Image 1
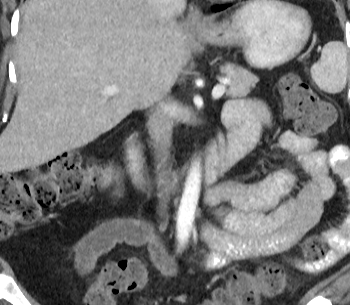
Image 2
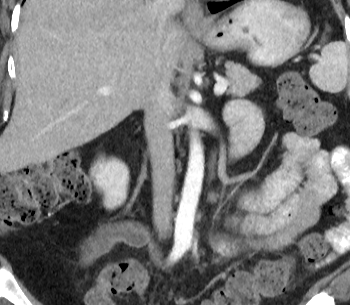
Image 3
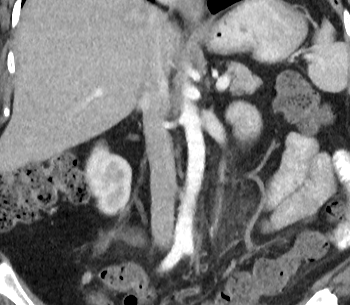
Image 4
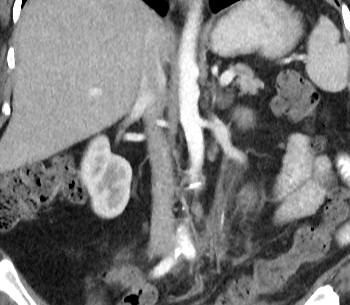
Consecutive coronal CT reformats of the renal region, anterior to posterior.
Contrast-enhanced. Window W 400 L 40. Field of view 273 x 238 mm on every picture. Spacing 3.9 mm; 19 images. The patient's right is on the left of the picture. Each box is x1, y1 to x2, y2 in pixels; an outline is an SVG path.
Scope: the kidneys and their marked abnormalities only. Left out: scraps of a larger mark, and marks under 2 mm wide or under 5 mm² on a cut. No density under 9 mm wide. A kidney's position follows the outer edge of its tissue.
The right kidney comes into view on image 2. No lesion is marked on images 1 to 4.
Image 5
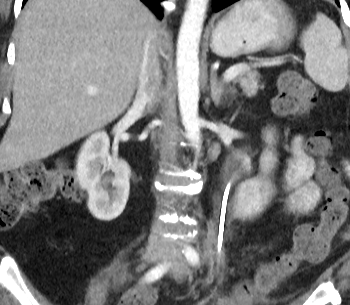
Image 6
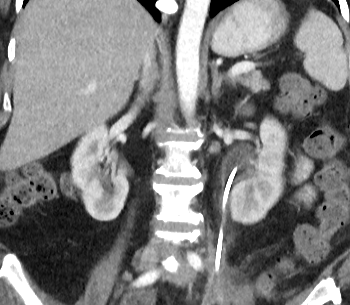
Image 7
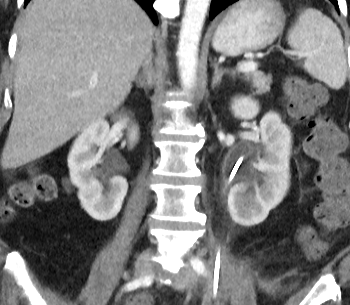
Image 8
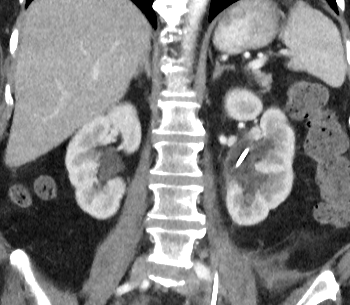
The left kidney comes into view on image 5. Images 5 to 8: no lesion recorded.
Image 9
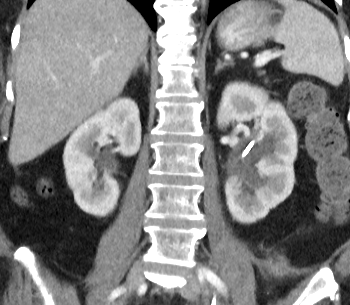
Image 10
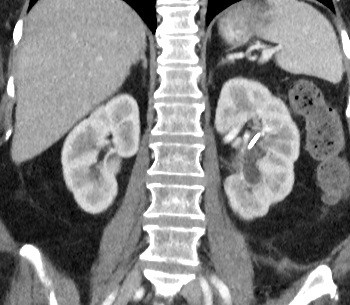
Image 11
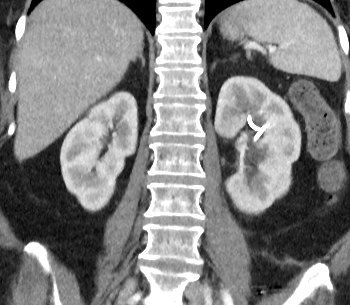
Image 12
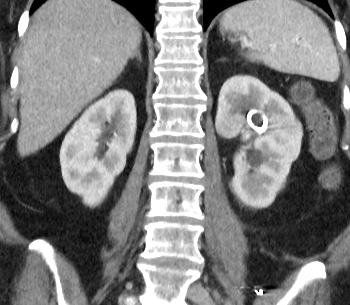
Image 10: right kidney x1=59 y1=92 x2=142 y2=216 and left kidney x1=213 y1=75 x2=301 y2=222. No lesion is marked on images 9 to 12.
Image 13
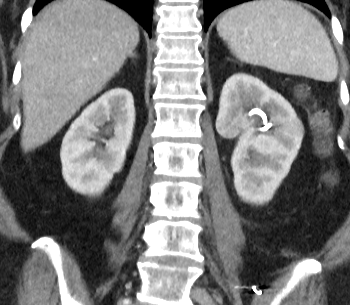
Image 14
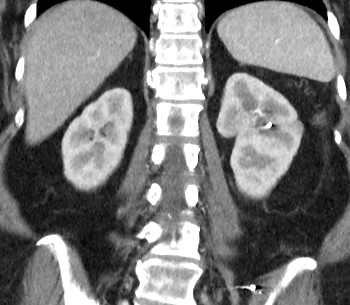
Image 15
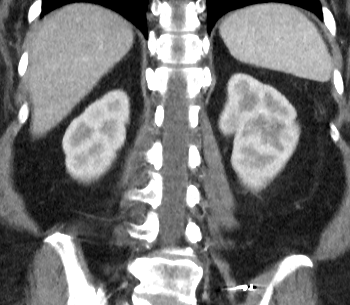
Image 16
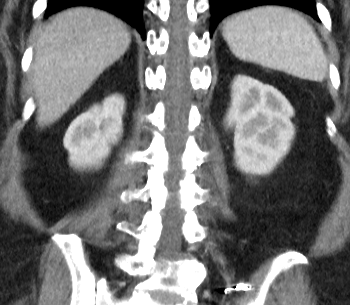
On image 16, right kidney x1=62 y1=93 x2=126 y2=170 and left kidney x1=224 y1=73 x2=296 y2=177. No lesion is marked on images 13 to 16.
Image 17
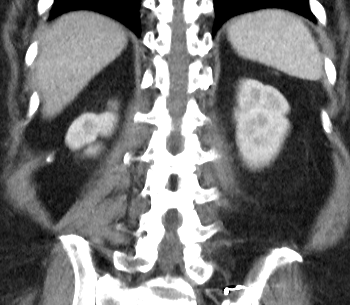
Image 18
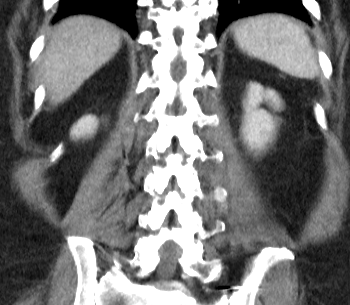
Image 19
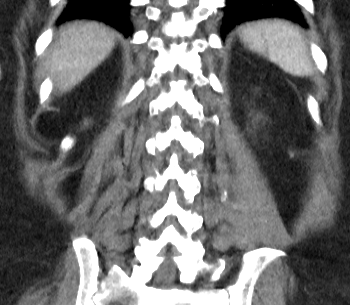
Image 18: right kidney x1=69 y1=113 x2=99 y2=141 and left kidney x1=240 y1=81 x2=283 y2=152. No lesion is marked on images 17 to 19. The left kidney ends on image 18. The right kidney ends on image 18.
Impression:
The right kidney measures about 11 cm from pole to pole (tissue volume about 150 mL), with no marked lesions.
The left kidney measures about 12.5 cm from pole to pole (tissue volume about 170 mL), with no marked lesions.